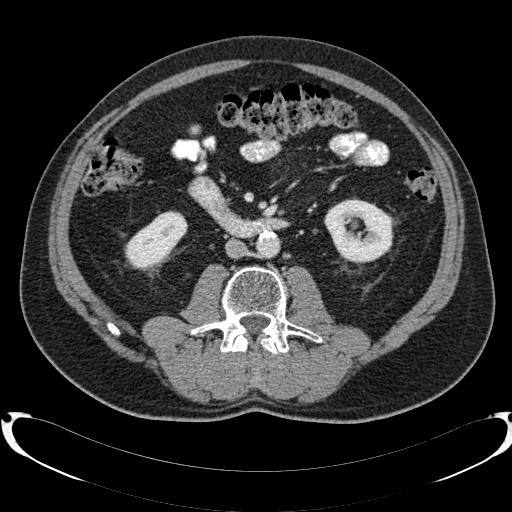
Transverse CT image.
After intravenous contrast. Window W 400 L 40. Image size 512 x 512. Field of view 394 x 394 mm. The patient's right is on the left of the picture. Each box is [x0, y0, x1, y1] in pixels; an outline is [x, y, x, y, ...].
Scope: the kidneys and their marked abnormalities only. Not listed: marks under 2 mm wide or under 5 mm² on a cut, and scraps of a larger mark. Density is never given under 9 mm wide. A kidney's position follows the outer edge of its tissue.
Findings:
Right kidney tissue: outline [164, 212, 177, 212, 181, 214, 187, 221, 188, 228, 183, 237, 177, 242, 163, 260, 147, 270, 137, 269, 130, 263, 127, 258, 126, 245, 134, 235, 144, 227, 149, 225, 156, 217], at the level of its lower pole. Left kidney tissue: outline [349, 200, 364, 201, 383, 212, 389, 218, 391, 227, 390, 235, 392, 237, 389, 249, 383, 255, 369, 262, 350, 261, 343, 255, 334, 243, 333, 235, 330, 233, 325, 223, 326, 216, 327, 217, 328, 214, 338, 204]; the slice crosses its lower pole.
No focal abnormality is marked in either kidney on this image.